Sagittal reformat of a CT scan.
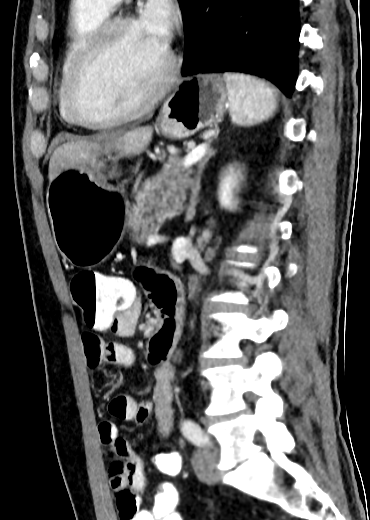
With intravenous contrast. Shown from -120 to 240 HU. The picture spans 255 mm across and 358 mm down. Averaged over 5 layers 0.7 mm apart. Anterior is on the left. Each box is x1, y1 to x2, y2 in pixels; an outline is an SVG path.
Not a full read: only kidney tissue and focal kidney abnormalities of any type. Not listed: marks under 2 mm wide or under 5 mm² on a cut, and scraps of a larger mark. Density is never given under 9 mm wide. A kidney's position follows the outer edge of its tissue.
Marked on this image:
Left kidney tissue: outline M227 170H232L235 173L238 174V182L236 184V187L233 190V192L238 199V204L236 206V208L233 210L222 208L219 203L218 198L219 182L222 176Z.
The left kidney shows no marked focal abnormality here.